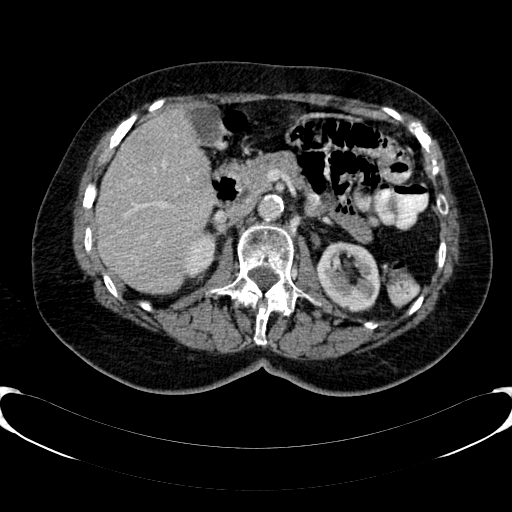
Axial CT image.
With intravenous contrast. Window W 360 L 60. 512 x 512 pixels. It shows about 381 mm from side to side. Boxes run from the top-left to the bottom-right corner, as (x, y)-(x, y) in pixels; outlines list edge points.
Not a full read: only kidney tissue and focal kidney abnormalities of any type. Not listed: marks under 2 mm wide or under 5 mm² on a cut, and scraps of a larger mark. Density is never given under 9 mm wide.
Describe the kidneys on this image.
The right renal parenchyma is at (183, 231)-(217, 279), at the level of its upper third. Left kidney (315, 241)-(382, 312).
Focal abnormality of the left kidney, at (343, 305)-(350, 312); under 5 mm on this cut.